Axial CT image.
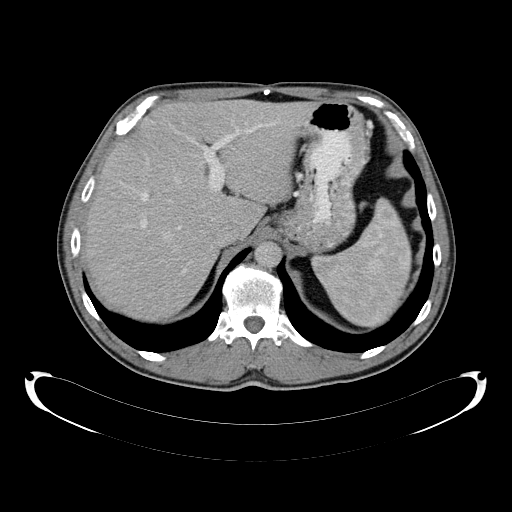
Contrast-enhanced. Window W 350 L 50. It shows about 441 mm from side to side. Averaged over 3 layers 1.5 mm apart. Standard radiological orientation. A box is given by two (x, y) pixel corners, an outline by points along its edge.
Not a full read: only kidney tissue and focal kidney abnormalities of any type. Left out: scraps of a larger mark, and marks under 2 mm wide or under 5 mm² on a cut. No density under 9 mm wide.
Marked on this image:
This slice is less than 3 cm above the level of the kidneys and shows no kidney.